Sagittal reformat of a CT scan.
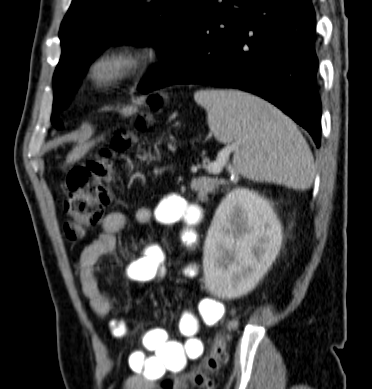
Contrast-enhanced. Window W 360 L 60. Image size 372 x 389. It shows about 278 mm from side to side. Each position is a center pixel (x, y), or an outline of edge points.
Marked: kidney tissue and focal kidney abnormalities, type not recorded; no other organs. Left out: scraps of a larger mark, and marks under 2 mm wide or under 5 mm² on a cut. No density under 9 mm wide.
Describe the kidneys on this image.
Left kidney tissue: outline (236, 187) (244, 187) (249, 190) (256, 191) (272, 206) (283, 226) (282, 238) (278, 248) (277, 255) (272, 266) (259, 280) (250, 293) (248, 295) (235, 299) (221, 299) (208, 294) (207, 281) (203, 266) (203, 253) (205, 249) (206, 237) (218, 205) (225, 194).
No focal abnormality is recorded in the left kidney on this cut.